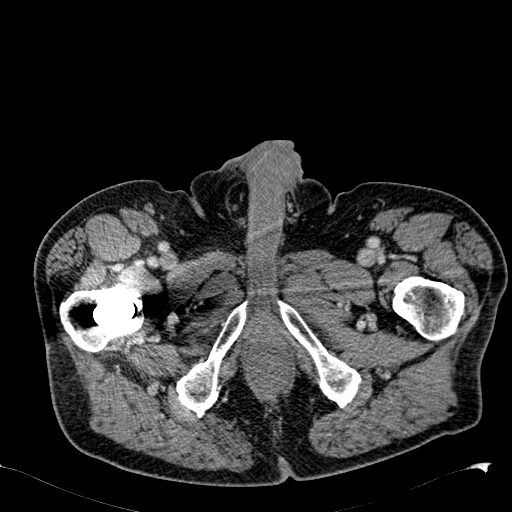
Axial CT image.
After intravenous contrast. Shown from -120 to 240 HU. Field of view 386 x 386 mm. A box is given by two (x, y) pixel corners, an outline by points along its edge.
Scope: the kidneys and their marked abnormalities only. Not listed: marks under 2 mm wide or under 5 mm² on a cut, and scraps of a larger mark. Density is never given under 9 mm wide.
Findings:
The slice lies below the level of the kidney, by about 19 cm; no kidney tissue is cut.